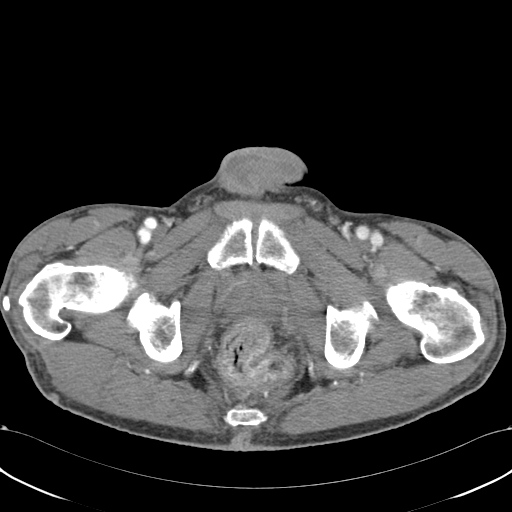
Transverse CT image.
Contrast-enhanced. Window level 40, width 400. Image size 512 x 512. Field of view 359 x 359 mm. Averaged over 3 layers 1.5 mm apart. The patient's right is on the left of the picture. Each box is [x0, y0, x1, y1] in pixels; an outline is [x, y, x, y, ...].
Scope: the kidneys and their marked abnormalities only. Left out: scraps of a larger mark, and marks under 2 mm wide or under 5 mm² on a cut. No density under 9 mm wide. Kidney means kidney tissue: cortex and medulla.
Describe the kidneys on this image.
No kidney is on this slice, which lies about 18 cm below the level of the kidney.